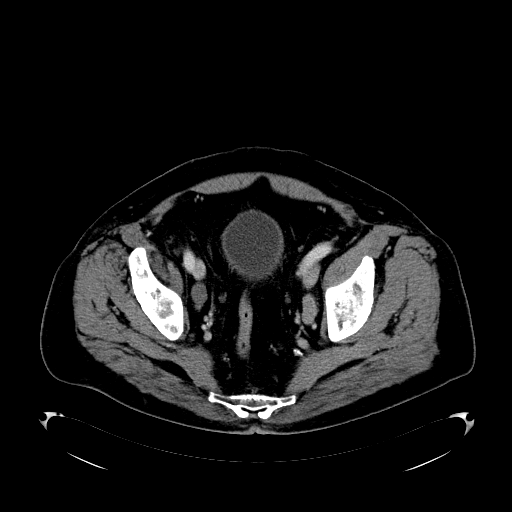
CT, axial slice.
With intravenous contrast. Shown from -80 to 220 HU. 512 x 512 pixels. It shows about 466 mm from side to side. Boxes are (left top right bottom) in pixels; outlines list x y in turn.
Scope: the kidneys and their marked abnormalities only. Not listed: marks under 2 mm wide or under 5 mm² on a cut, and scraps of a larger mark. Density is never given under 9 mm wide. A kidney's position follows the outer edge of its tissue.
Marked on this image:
This slice is roughly 16 cm below the level of the kidneys and shows no kidney.